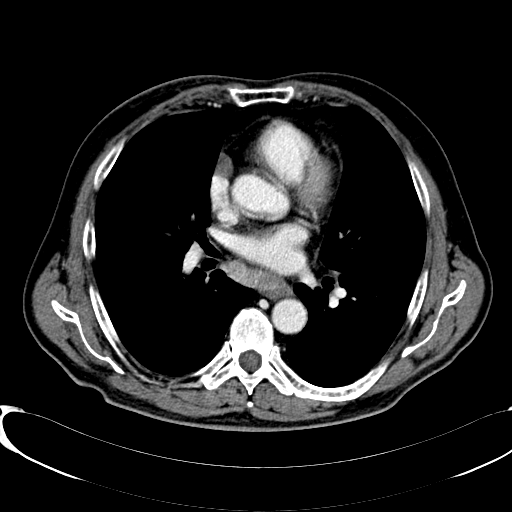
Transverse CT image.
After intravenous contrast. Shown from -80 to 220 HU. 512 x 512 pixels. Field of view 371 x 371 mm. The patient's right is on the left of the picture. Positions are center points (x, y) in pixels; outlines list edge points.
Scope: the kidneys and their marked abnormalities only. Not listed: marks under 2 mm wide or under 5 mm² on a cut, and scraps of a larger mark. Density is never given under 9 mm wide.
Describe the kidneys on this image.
This slice is about 12 cm above the level of the kidneys and shows no kidney.